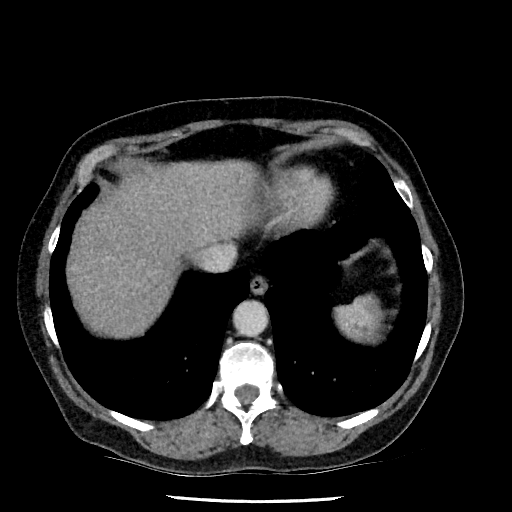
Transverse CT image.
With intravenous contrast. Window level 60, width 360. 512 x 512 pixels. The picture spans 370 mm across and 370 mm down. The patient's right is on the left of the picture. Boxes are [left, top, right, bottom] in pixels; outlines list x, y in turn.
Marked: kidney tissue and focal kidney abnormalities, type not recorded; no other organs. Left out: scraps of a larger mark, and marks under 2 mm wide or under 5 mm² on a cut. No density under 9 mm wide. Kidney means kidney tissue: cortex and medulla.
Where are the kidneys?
This slice is about 5 cm above the level of the kidneys and shows no kidney.
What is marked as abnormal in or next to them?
None.